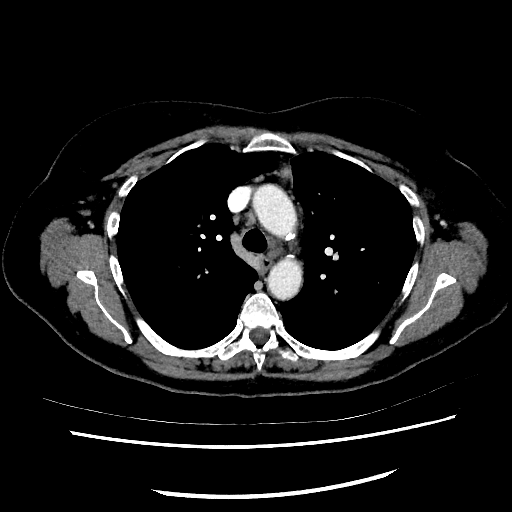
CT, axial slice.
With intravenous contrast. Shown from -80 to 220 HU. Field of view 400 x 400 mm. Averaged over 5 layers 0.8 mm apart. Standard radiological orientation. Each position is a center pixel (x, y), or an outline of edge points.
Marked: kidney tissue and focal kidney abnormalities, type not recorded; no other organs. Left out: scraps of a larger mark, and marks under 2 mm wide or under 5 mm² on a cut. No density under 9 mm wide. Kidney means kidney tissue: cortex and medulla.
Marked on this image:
This slice is about 16 cm above the level of the kidneys and shows no kidney.